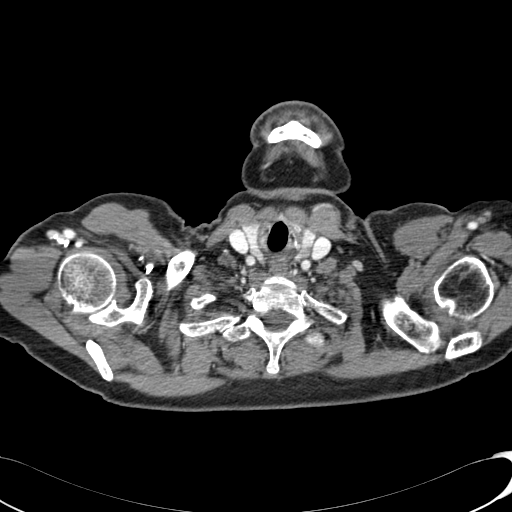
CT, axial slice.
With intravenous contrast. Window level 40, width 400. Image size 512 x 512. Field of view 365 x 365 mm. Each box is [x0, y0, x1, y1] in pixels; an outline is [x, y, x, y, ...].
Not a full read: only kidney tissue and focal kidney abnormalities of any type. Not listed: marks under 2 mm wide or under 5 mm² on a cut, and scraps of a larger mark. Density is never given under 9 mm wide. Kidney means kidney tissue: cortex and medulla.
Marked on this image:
The slice lies above the level of the kidneys, by roughly 24 cm; no kidney tissue is cut.